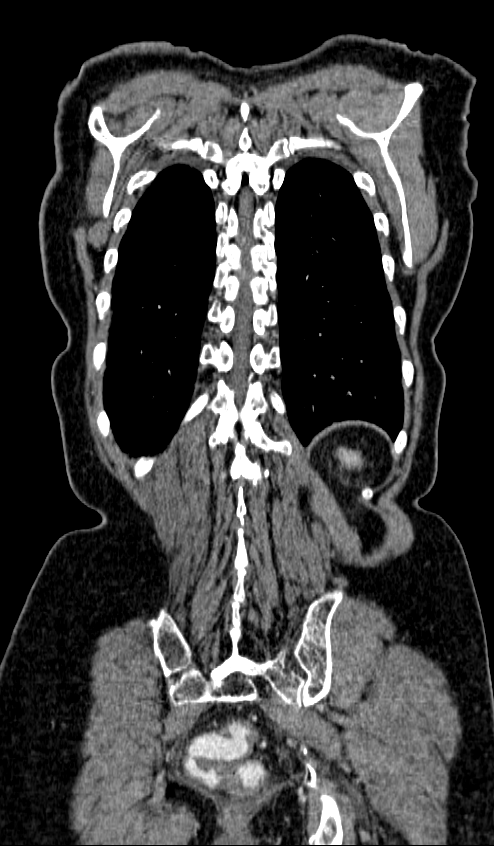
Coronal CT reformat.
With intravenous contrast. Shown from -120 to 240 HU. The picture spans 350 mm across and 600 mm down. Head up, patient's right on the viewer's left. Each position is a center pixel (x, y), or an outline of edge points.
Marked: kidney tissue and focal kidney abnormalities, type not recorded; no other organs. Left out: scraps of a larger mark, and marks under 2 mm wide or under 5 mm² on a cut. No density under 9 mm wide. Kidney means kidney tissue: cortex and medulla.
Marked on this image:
The right kidney is not seen on this cut. Left kidney tissue: outline (341, 446) (346, 447) (351, 451) (356, 451) (360, 455) (360, 458) (362, 460) (362, 465) (358, 468) (347, 468) (345, 467) (339, 461) (338, 456) (336, 454) (336, 451).
No focal lesion is recorded in the left kidney on this cut.